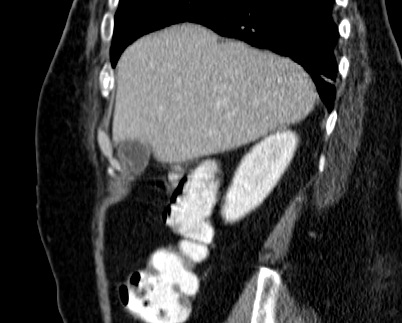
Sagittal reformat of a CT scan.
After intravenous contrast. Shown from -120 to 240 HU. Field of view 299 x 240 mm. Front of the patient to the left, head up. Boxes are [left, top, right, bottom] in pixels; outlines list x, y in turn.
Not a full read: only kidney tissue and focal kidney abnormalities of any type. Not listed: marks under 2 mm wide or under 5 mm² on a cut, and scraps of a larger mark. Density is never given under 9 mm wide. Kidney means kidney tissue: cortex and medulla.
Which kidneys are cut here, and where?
Right kidney tissue: outline [282, 131, 289, 131, 296, 137, 296, 147, 292, 159, 281, 175, 280, 179, 259, 205, 240, 218, 235, 220, 227, 220, 223, 214, 223, 207, 226, 201, 227, 193, 234, 181, 235, 175, 241, 162, 246, 155, 264, 139, 270, 135].
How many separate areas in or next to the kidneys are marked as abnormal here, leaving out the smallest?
None.
No focal lesion is recorded in the right kidney on this cut.